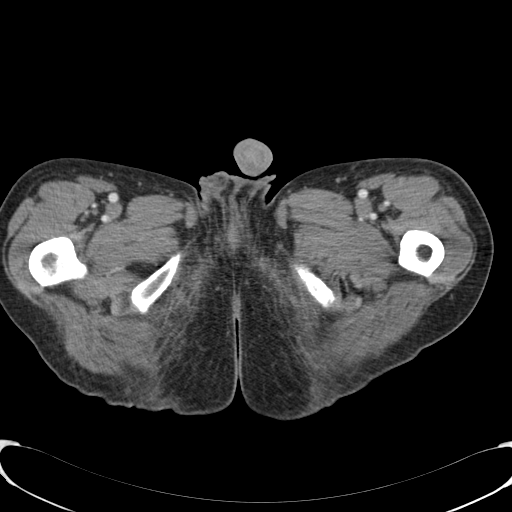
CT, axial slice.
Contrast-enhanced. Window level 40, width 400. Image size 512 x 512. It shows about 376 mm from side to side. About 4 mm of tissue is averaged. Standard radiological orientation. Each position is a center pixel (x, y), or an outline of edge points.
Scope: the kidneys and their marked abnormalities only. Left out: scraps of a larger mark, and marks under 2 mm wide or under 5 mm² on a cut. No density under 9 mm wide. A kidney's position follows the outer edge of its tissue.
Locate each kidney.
The slice lies below the level of the kidneys, by roughly 23 cm; no kidney tissue is cut.
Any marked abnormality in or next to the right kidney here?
No.
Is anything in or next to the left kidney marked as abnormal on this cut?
No.